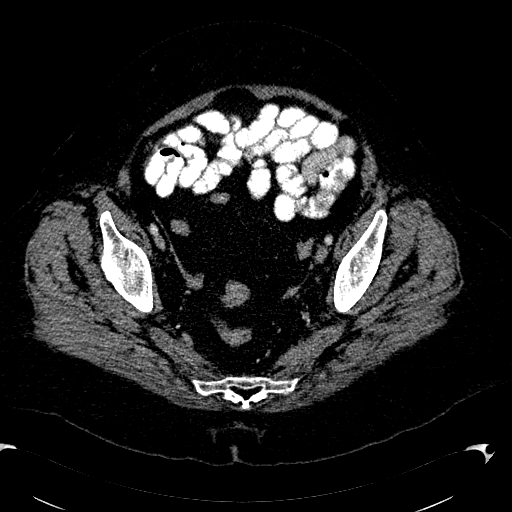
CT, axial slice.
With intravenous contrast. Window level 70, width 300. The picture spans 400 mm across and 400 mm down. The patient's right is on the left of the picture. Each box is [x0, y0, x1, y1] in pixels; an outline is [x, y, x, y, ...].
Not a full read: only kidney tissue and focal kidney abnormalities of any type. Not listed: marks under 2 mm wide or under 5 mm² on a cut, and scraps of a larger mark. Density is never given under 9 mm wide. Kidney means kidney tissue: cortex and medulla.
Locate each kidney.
The slice lies below the level of the kidneys, by roughly 13 cm; no kidney tissue is cut.
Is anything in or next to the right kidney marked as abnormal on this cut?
No.
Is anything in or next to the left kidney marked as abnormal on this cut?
No.